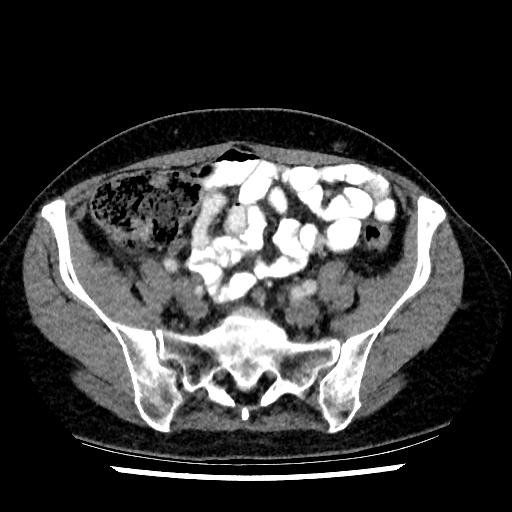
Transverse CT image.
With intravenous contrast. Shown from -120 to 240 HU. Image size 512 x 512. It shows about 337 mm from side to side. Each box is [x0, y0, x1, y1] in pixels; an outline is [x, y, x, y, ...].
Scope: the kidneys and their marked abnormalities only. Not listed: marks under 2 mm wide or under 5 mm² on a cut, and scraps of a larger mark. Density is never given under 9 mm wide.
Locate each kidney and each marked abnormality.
The slice lies below the level of the kidneys, by about 8 cm; no kidney tissue is cut.